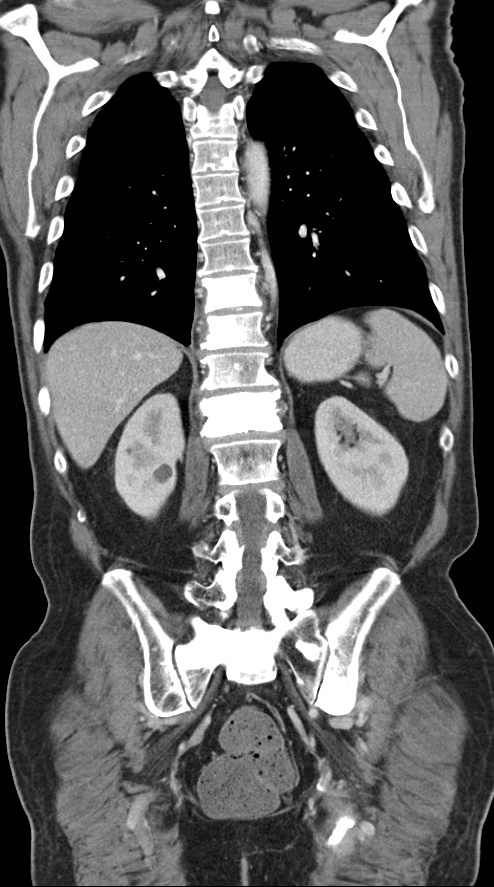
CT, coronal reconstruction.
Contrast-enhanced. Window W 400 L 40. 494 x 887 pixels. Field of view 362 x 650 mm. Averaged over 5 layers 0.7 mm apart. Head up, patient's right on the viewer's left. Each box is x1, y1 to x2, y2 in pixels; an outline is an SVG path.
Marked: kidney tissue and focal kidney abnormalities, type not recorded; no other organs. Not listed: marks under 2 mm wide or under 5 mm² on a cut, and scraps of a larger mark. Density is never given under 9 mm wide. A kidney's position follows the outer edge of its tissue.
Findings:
Right kidney tissue: x1=112 y1=391 x2=187 y2=520. Left kidney tissue: x1=313 y1=395 x2=411 y2=516.
Focal lesion of the right kidney, lateral part, 5 mm, at x1=124 y1=446 x2=133 y2=455. The right kidney has a focal lesion of 15 mm, medial mid portion, at x1=152 y1=462 x2=173 y2=484; about 15 HU inside, near water density.
The left kidney shows no marked focal lesion here.
Summary: two marked focal lesions, the largest 15 mm on the right.